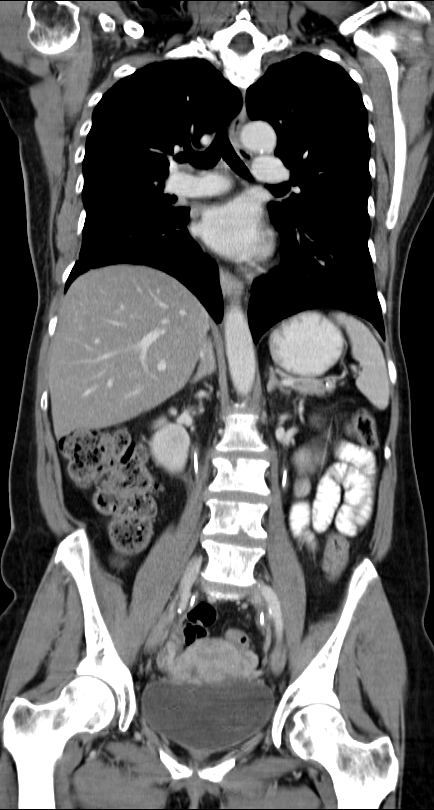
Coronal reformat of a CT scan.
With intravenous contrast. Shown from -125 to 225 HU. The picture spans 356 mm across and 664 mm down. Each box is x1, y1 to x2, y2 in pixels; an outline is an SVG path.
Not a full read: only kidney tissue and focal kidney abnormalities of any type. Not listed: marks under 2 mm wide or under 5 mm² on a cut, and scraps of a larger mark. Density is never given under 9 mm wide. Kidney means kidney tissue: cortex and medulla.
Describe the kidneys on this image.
Right kidney tissue: outline M166 423L169 425L179 424L185 429L189 438V448L187 449V462L180 472H169L157 461L152 450V439L157 434L162 424Z. Left kidney tissue: outline M302 450H309L311 452L313 459L312 468H309L307 470H301L298 468L296 463V456Z.
No focal abnormality is marked in either kidney on this image.